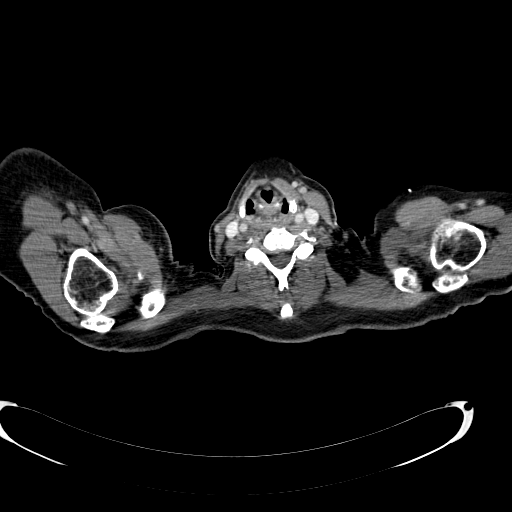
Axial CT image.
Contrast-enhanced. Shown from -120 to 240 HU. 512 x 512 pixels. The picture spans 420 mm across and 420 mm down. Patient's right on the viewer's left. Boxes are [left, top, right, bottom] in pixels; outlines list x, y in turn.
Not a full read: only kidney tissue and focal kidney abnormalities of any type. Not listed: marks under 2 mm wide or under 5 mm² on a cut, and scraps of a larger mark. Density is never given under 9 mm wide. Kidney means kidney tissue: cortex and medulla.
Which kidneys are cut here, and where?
The slice lies above the level of the kidneys, by about 28 cm; no kidney tissue is cut.
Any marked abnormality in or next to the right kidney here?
No.
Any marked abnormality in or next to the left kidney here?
No.